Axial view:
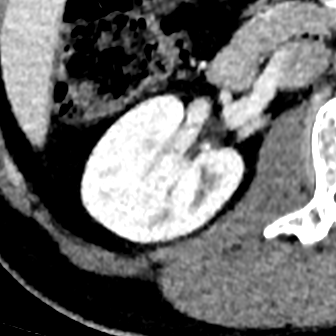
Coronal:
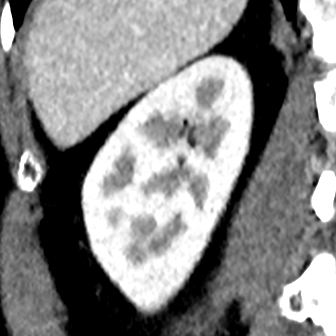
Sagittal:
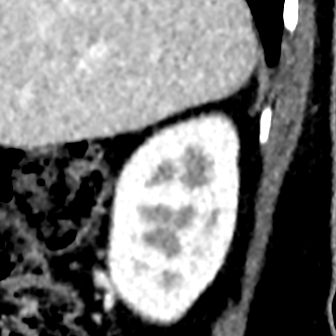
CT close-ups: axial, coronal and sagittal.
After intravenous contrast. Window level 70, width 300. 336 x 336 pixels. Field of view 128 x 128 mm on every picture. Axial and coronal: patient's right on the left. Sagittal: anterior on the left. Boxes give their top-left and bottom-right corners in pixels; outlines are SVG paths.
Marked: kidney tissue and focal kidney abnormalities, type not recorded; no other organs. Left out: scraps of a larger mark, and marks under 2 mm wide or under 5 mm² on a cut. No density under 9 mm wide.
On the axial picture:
Right kidney tissue: outline M155 96H177L185 105V118L181 124V128L175 133L167 147V154L170 157L192 162L213 149H234L242 158V176L230 198L195 229L183 235H178L161 241L139 242L116 235L102 227L86 211L81 202V184L83 180V173L87 168V160L91 159L105 135L130 110L136 108L146 100Z; the slice crosses its mid portion.
No abnormality is recorded in the right kidney on this cut.
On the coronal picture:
Right kidney tissue: outline M211 55H226L230 57L246 69L251 77V126L245 144L244 162L237 173V178L232 187L227 204L219 216L211 235L194 263L193 268L183 286L161 309L155 311L140 310L131 304L123 295L118 285L99 259L93 247L88 226L84 217V209L81 203L83 183L89 172L95 166L96 160L120 124L133 109L165 80L191 66L198 60Z.
The right kidney shows no marked abnormality here.
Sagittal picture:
Right kidney tissue: outline M201 118H216L226 122L231 127L236 146V168L239 184V193L234 210V222L225 255L212 280L202 295L186 310L170 317L157 318L144 314L131 303L114 280L107 253L112 243L111 224L115 212L116 195L131 160L153 138L169 127Z.
The right kidney shows no marked abnormality here.